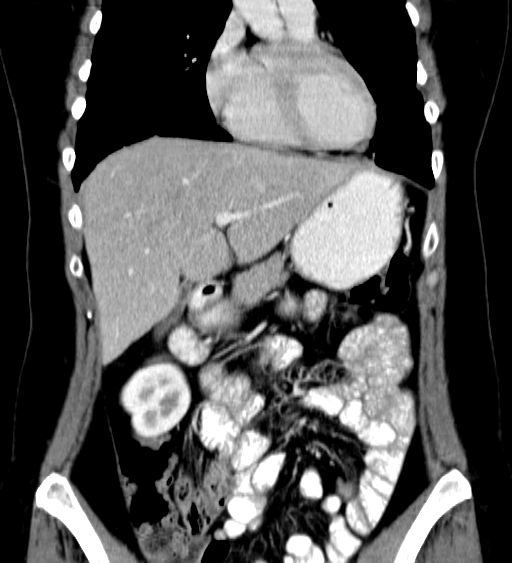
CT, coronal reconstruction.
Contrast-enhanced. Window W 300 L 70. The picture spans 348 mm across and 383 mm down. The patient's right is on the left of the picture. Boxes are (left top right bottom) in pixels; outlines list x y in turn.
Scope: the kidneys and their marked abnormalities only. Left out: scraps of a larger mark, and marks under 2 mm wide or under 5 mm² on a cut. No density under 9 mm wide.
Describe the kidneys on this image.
Right kidney tissue: outline (150 363 176 364 180 368 190 389 191 398 187 412 181 420 168 432 154 439 147 439 136 432 130 413 119 401 133 374 143 369 147 364). The left kidney is not seen on this cut.
The right kidney shows no marked lesion here.